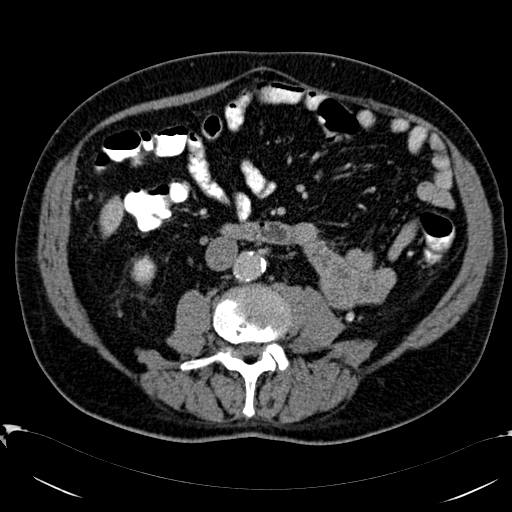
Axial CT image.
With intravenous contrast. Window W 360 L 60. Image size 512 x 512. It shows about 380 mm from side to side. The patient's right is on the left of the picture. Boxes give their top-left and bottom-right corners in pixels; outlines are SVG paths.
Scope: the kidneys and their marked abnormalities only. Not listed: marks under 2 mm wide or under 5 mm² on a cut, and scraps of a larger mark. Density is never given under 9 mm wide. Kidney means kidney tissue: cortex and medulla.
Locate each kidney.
Right kidney x1=131 y1=255 x2=157 y2=285, at the level of its lower pole. The left kidney is not seen on this cut.
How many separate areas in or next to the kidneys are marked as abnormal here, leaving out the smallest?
None.
No lesion is recorded in the right kidney on this cut.